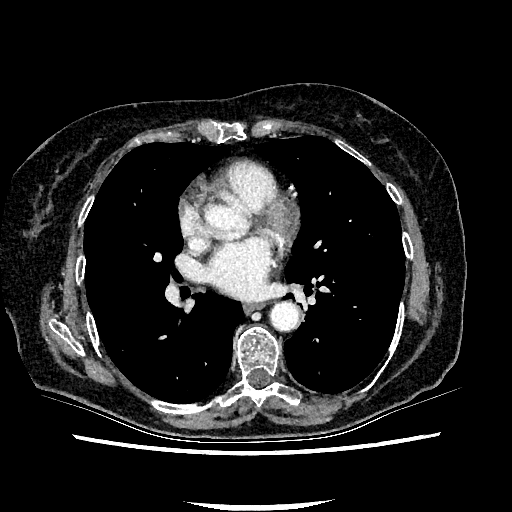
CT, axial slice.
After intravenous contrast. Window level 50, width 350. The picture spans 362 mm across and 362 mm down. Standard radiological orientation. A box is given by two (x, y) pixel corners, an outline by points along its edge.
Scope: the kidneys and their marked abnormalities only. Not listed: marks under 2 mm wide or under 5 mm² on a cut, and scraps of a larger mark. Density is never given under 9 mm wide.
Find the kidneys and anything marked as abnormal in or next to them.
The slice lies above the level of the kidneys, by about 12 cm; no kidney tissue is cut.